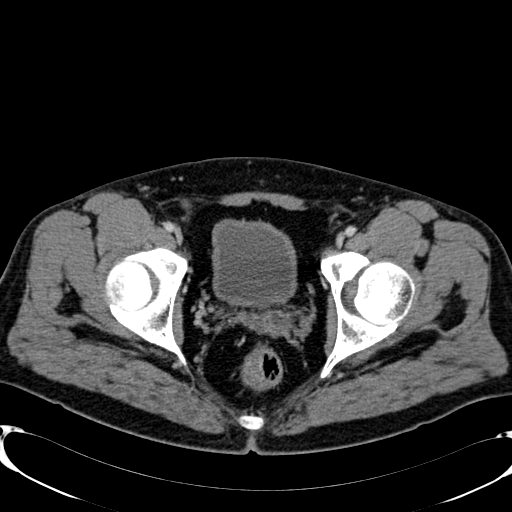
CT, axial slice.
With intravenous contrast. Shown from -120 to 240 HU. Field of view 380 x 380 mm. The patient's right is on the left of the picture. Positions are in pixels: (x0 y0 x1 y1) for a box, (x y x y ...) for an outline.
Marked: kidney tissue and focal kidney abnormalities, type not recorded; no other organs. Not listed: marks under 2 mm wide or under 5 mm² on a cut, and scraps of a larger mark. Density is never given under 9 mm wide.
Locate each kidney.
The slice lies below the level of the kidneys, by about 21 cm; no kidney tissue is cut.
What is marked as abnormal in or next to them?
None.